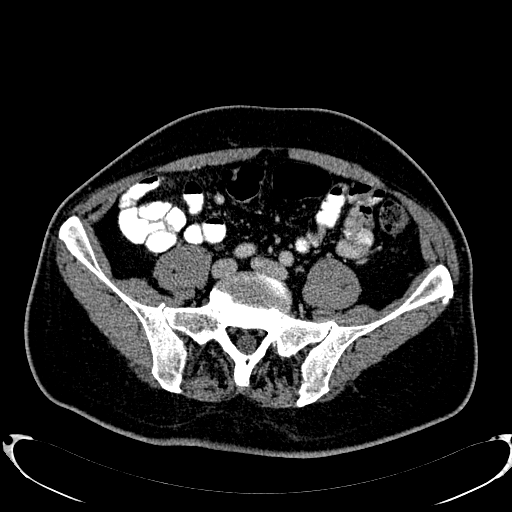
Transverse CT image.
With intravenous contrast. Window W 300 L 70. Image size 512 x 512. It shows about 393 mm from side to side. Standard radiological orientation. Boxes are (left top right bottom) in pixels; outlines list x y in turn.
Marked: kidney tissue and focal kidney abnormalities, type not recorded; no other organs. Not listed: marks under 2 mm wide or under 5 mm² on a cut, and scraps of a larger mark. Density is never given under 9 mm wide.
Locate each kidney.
The slice lies below the level of the kidneys, by roughly 5 cm; no kidney tissue is cut.
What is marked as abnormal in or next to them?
None.